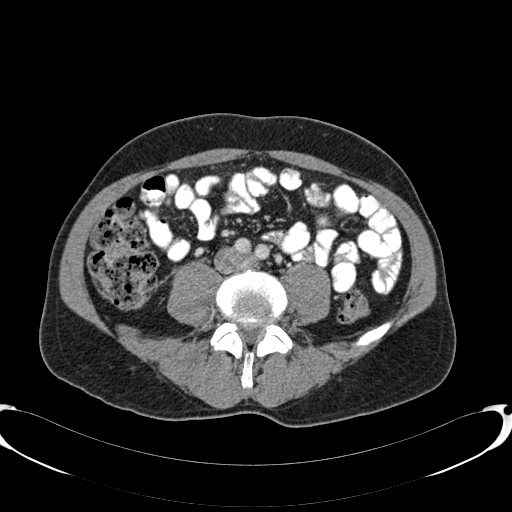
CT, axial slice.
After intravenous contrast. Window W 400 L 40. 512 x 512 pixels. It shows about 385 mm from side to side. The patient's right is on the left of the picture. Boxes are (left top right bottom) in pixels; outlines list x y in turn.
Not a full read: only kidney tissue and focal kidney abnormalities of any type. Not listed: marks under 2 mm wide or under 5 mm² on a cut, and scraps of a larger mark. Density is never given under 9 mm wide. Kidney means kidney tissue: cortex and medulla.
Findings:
No kidney is on this slice, which lies less than 3 cm below the level of the kidneys.